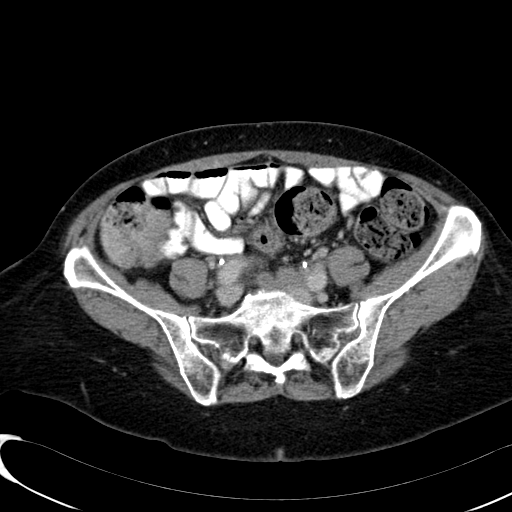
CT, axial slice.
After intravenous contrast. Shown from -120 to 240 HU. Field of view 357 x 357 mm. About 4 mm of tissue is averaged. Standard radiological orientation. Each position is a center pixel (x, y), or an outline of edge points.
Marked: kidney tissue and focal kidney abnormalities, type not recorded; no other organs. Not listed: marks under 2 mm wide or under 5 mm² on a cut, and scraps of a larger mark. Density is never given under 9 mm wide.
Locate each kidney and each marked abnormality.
No kidney is on this slice, which lies about 7 cm below the level of the kidneys.